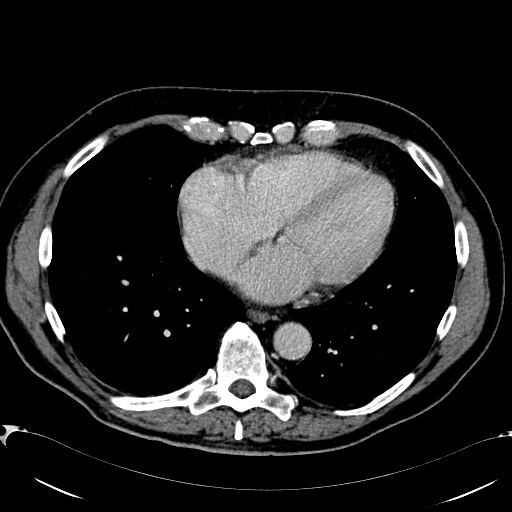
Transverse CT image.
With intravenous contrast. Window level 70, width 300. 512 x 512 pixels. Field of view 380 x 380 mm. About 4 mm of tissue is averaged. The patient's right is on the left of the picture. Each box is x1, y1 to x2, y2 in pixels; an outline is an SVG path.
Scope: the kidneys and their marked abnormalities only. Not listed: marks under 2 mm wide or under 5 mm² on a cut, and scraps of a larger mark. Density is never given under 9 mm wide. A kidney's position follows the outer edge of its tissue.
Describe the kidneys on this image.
This slice is roughly 9 cm above the level of the kidney and shows no kidney.